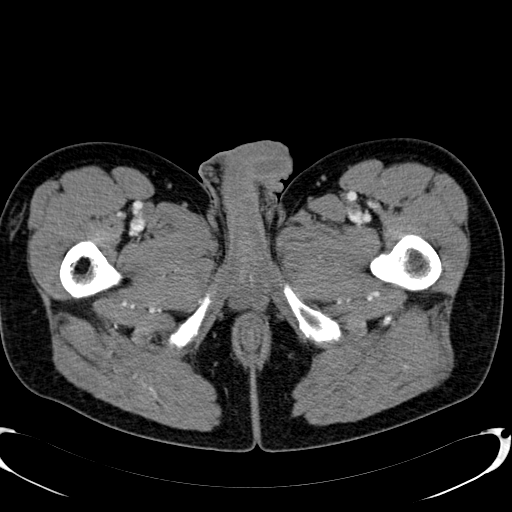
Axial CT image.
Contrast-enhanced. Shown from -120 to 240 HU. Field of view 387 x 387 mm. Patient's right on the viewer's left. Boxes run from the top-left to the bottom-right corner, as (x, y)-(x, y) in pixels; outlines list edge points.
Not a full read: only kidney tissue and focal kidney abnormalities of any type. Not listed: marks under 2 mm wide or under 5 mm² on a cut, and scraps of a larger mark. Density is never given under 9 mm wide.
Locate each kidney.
No kidney is on this slice, which lies roughly 29 cm below the level of the kidney.
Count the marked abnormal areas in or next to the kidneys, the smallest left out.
None.